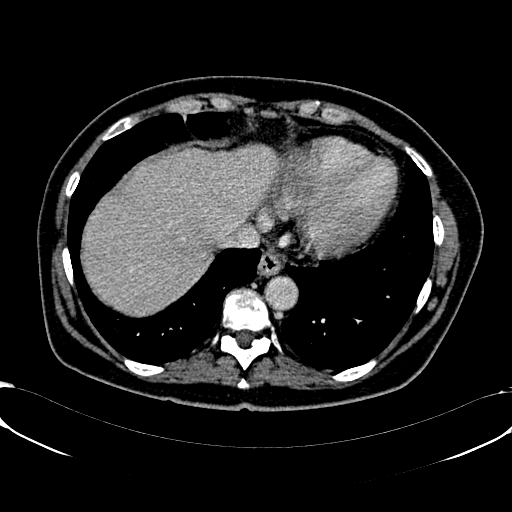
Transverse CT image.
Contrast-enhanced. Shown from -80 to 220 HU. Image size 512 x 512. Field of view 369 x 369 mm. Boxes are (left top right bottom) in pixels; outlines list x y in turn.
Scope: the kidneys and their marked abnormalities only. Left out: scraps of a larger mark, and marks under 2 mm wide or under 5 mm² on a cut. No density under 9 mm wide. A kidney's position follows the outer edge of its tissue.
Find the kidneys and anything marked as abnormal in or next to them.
This slice is roughly 6 cm above the level of the kidneys and shows no kidney.